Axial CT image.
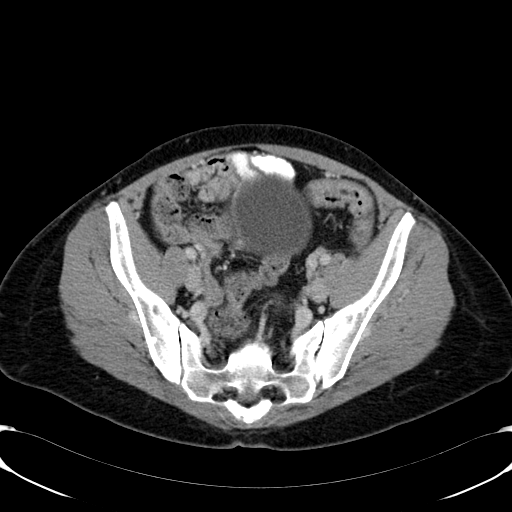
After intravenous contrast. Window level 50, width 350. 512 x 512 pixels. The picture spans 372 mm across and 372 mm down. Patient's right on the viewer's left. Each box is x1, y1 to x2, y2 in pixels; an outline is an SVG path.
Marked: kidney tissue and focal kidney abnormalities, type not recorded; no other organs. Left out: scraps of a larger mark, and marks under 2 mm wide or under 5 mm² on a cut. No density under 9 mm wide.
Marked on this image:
The slice lies below the level of the kidneys, by roughly 8 cm; no kidney tissue is cut.